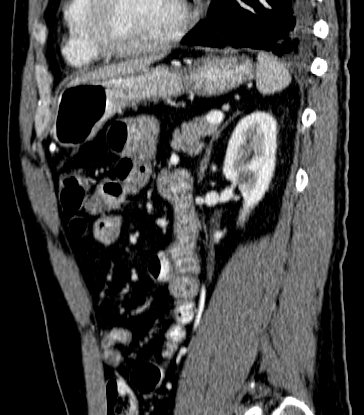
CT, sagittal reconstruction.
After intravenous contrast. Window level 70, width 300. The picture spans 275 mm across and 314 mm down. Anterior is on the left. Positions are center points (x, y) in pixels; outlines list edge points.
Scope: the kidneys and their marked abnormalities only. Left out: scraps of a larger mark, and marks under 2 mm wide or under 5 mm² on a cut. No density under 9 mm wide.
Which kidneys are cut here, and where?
Left kidney tissue: outline (255, 111) (267, 111) (271, 113) (275, 118) (276, 124) (278, 126) (278, 136) (276, 138) (275, 169) (272, 174) (270, 186) (265, 196) (250, 211) (243, 224) (239, 224) (239, 215) (241, 213) (241, 208) (243, 205) (243, 197) (237, 186) (231, 184) (223, 174) (223, 161) (226, 156) (227, 145) (229, 143) (231, 135) (234, 132) (235, 127) (244, 117).
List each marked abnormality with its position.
Focal lesion of the left kidney, mid portion, 13 x 9 mm, at center (245, 177).